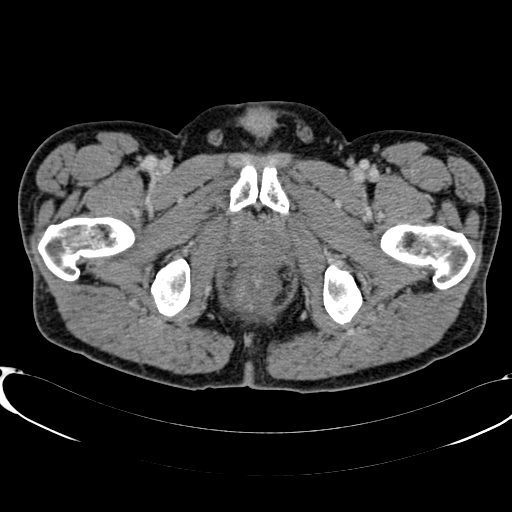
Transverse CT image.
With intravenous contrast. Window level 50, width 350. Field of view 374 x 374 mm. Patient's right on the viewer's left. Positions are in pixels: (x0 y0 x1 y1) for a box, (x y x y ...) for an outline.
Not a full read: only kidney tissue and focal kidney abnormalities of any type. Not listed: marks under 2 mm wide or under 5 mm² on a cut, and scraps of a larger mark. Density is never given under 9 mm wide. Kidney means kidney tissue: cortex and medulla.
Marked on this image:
The slice lies below the level of the kidneys, by roughly 22 cm; no kidney tissue is cut.